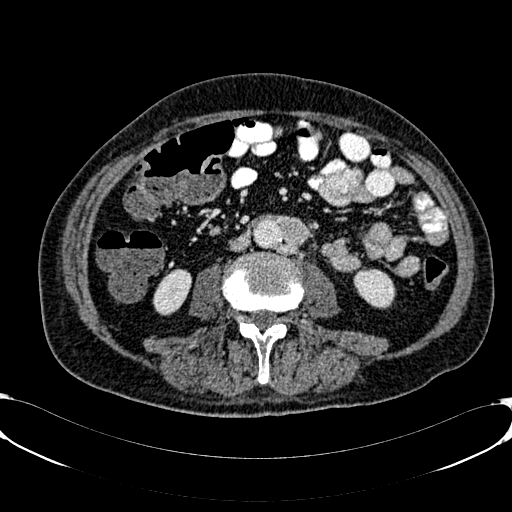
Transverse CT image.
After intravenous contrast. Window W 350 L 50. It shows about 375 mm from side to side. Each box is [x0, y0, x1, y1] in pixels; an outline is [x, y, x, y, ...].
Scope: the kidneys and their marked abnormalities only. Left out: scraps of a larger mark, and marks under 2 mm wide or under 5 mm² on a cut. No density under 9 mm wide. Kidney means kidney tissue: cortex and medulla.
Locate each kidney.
Right kidney tissue: [152, 268, 194, 316], cut through its lower pole. Left kidney [352, 267, 397, 310], cut through its lower pole.
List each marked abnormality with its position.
No abnormality is recorded in either kidney on this cut.